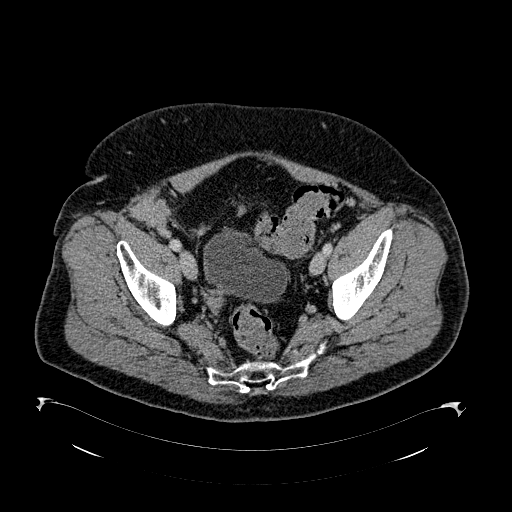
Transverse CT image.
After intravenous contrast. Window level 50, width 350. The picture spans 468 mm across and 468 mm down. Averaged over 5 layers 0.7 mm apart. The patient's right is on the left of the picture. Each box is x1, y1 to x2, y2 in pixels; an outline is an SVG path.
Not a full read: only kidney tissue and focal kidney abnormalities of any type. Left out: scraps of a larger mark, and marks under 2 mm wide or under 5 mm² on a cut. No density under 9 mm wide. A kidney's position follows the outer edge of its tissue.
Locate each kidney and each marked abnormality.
This slice is roughly 16 cm below the level of the kidneys and shows no kidney.